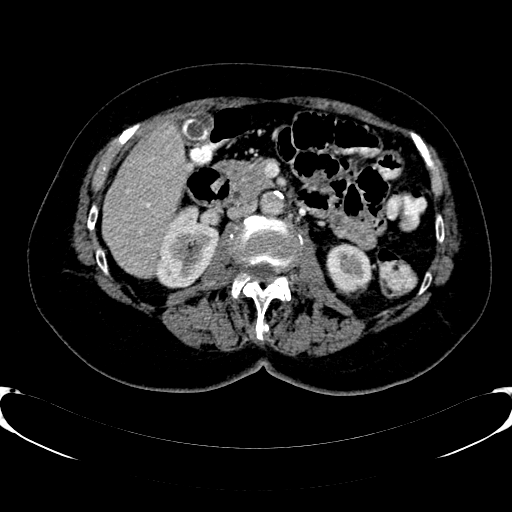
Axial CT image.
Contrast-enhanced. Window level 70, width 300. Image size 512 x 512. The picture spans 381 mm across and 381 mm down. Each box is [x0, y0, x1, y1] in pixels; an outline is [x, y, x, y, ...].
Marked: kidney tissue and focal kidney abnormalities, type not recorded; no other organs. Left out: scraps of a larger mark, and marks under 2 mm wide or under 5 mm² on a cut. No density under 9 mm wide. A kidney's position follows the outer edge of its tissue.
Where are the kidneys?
The right renal parenchyma is at [156, 206, 221, 290]; the slice crosses its upper pole. The left renal parenchyma is at [326, 245, 372, 291], cut through its lower pole.
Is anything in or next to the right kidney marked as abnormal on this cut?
No. The right kidney shows no marked abnormality here.
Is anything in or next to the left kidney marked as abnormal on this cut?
No. No focal abnormality is marked in the left kidney on this image.